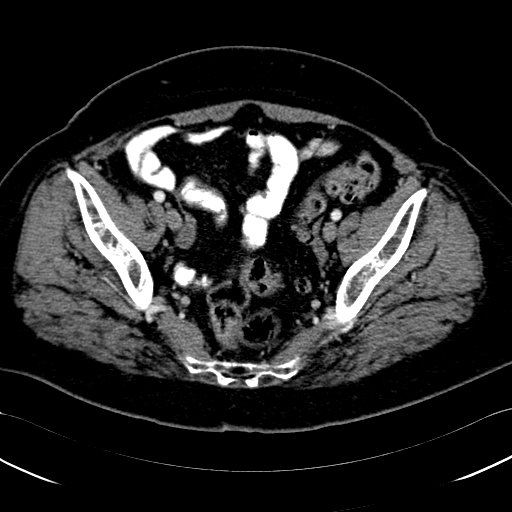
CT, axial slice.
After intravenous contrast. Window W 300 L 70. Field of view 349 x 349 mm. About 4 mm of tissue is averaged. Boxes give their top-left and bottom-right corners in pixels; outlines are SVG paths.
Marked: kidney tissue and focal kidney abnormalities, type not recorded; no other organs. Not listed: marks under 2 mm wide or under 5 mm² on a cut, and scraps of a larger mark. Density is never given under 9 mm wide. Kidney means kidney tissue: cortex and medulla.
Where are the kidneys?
This slice is about 11 cm below the level of the kidneys and shows no kidney.
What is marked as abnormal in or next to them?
None.